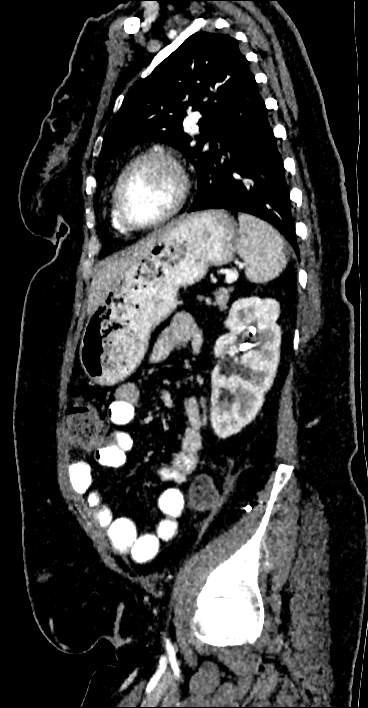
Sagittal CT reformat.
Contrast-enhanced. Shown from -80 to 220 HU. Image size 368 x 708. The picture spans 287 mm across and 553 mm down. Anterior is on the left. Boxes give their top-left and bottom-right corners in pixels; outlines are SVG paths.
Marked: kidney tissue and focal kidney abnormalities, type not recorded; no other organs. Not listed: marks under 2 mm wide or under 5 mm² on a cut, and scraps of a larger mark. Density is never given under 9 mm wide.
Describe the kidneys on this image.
Left kidney tissue: outline M248 297L271 298L279 304V317L277 319V323L281 330L279 364L270 389L265 396L263 404L257 416L235 435L230 437H219L213 430L211 424L212 372L213 368L216 365V357L213 353V348L215 346L216 340L222 334L232 335L234 333L231 328V329L226 327V320L229 316L230 309L233 304L240 298Z.
No focal abnormality is marked in the left kidney on this image.